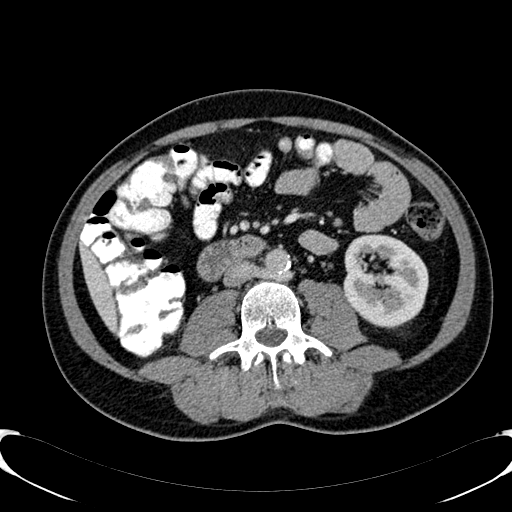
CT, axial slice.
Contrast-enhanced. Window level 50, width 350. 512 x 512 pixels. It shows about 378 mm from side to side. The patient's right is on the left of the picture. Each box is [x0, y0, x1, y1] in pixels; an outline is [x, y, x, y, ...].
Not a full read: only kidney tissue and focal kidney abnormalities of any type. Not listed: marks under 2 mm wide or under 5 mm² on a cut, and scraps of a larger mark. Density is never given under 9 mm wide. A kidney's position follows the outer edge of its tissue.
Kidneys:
The right kidney is absent. Left kidney tissue: [342, 233, 431, 328].